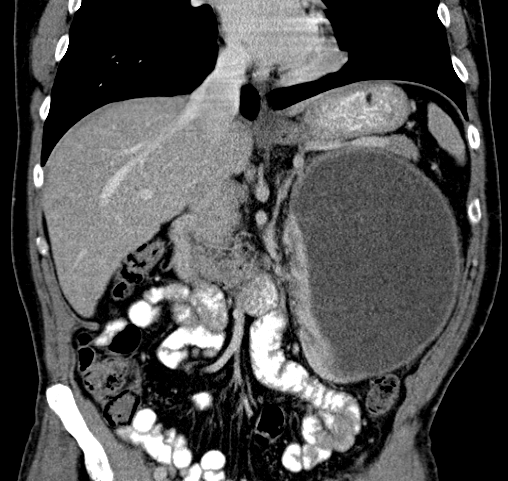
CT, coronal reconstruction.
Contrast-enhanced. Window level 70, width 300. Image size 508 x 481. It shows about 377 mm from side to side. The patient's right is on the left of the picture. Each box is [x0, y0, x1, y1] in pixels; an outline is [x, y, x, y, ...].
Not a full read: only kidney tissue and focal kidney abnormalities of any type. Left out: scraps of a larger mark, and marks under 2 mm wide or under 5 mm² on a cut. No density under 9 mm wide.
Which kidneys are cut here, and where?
No right kidney on this image. Left kidney tissue: outline [291, 210, 292, 215, 302, 232, 302, 248, 305, 256, 305, 274, 310, 290, 309, 304, 312, 313, 313, 324, 320, 329, 320, 333, 326, 342, 324, 344, 328, 350, 328, 357, 331, 362, 327, 365, 327, 372, 331, 375, 345, 379, 345, 382, 342, 383, 334, 383, 320, 377, 311, 366, 305, 353, 300, 327, 293, 308, 294, 284, 285, 260, 285, 225].
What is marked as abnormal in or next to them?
The left kidney has a focal abnormality of 175 x 133 mm, outline [354, 148, 387, 150, 400, 159, 410, 163, 414, 167, 423, 172, 431, 180, 445, 200, 452, 215, 458, 235, 460, 262, 458, 269, 459, 284, 451, 314, 441, 332, 434, 340, 427, 345, 423, 352, 416, 355, 400, 368, 359, 382, 345, 383, 343, 379, 327, 374, 328, 371, 326, 366, 330, 362, 327, 357, 328, 352, 325, 349, 325, 341, 320, 335, 320, 331, 313, 325, 312, 314, 309, 306, 310, 292, 304, 271, 305, 257, 302, 249, 302, 233, 292, 216, 292, 201, 294, 186, 311, 163, 331, 151]; average density 15 HU, darker than the nearby kidney tissue (about 95 HU).